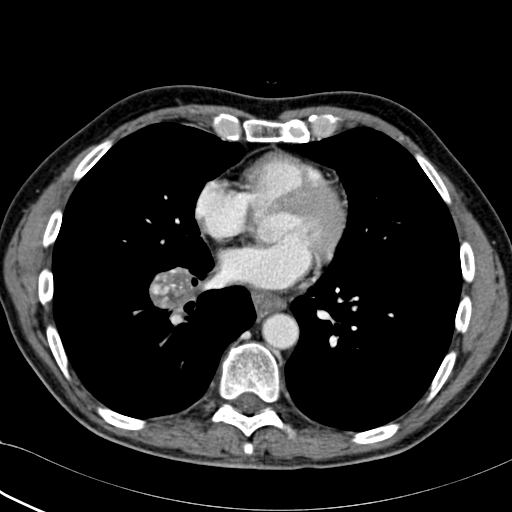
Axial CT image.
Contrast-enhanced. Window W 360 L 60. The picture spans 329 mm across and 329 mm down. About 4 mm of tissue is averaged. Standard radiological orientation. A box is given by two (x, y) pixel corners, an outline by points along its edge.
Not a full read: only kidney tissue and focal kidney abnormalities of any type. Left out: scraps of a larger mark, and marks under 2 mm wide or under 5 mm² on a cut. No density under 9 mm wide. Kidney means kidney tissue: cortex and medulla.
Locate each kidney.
No kidney is on this slice, which lies about 10 cm above the level of the kidney.
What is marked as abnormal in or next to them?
None.